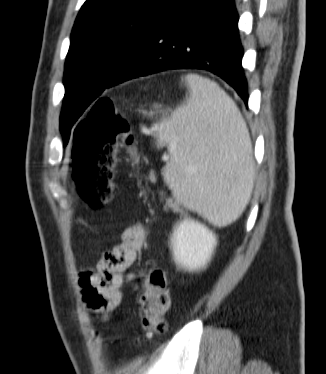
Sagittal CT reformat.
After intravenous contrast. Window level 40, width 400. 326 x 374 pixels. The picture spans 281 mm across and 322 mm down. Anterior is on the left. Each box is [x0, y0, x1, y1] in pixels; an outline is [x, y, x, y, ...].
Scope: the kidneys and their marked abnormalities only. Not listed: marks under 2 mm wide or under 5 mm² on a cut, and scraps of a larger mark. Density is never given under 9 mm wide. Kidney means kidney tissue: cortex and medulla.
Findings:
Left kidney tissue: outline [182, 218, 192, 218, 201, 222, 211, 231, 214, 232, 217, 237, 216, 249, 208, 265, 197, 272, 187, 272, 181, 270, 173, 261, 171, 252, 171, 235, 174, 226].